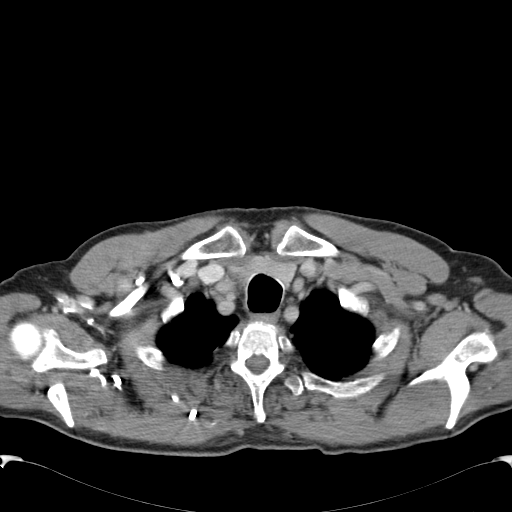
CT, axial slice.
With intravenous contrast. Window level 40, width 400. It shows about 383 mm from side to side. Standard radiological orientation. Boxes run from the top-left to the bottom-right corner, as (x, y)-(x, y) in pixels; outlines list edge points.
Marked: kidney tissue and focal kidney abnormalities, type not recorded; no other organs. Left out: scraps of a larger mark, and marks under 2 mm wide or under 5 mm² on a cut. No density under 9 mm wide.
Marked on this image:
This slice is about 24 cm above the level of the kidneys and shows no kidney.